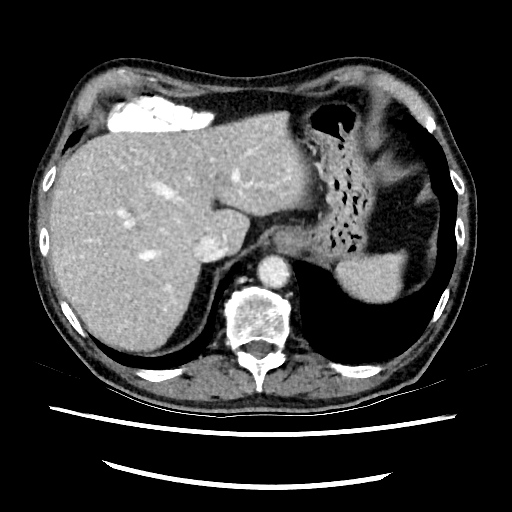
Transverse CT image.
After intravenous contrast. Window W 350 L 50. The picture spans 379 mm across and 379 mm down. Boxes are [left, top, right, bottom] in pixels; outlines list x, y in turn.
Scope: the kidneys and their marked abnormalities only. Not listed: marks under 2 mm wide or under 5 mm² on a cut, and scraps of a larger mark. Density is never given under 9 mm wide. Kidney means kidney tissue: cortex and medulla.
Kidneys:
No kidney is on this slice, which lies about 3 cm above the level of the kidneys.